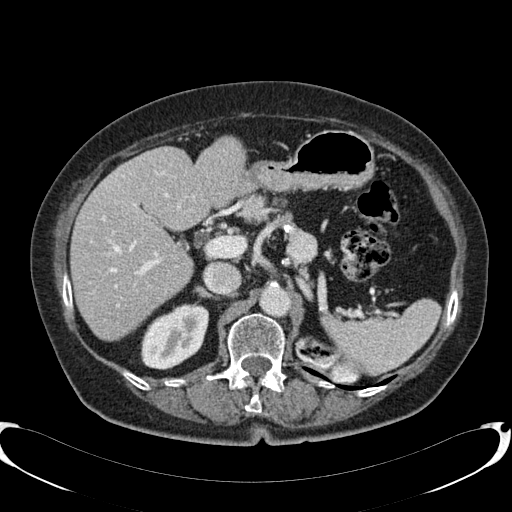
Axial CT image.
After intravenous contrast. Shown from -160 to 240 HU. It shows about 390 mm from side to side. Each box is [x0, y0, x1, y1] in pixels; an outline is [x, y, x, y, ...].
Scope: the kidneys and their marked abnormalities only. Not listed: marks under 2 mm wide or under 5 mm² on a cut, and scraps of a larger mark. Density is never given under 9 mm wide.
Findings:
Right kidney [140, 304, 210, 371], at the level of its upper third. The left kidney is not seen on this cut.
The right kidney shows no marked abnormality here.